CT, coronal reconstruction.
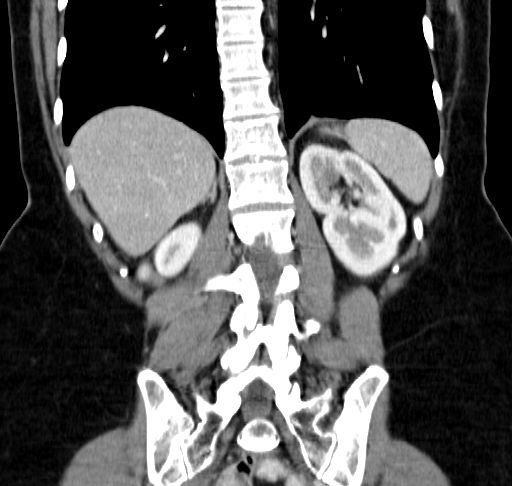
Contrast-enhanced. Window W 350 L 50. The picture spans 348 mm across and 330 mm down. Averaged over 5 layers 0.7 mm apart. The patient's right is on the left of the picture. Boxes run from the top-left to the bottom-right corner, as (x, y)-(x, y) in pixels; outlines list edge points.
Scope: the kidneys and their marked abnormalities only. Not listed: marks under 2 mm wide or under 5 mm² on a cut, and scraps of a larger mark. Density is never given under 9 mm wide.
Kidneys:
Right kidney tissue: in two parts, (136, 263)-(154, 281) and outline (184, 223) (196, 223) (199, 225) (201, 232) (199, 244) (187, 265) (178, 274) (168, 278) (159, 278) (158, 272) (155, 267) (154, 252) (163, 238) (171, 231). Left kidney tissue: (298, 143)-(408, 277).
No focal abnormality is recorded in either kidney on this cut.